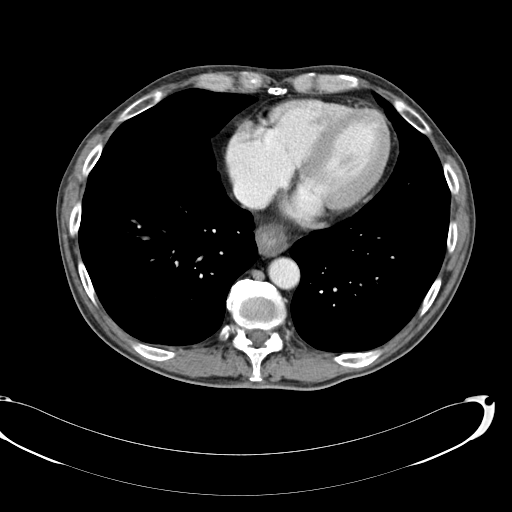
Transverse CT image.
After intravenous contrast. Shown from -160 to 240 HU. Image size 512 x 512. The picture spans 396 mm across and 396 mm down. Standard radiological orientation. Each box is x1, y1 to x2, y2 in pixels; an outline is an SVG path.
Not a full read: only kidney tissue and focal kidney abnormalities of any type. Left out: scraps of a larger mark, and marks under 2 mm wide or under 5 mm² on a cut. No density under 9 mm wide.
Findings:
No kidney is on this slice, which lies roughly 6 cm above the level of the kidney.